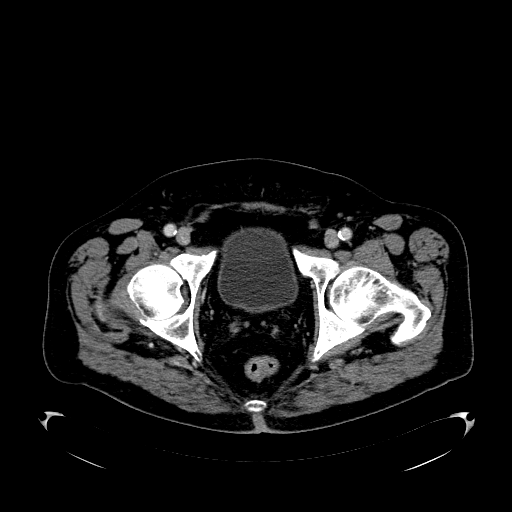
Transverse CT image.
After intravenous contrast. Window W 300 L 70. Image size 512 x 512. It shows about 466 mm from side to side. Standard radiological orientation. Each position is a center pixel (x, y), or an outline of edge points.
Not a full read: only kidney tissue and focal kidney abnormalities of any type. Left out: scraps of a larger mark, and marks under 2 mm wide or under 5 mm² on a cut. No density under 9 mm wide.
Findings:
The slice lies below the level of the kidneys, by about 21 cm; no kidney tissue is cut.